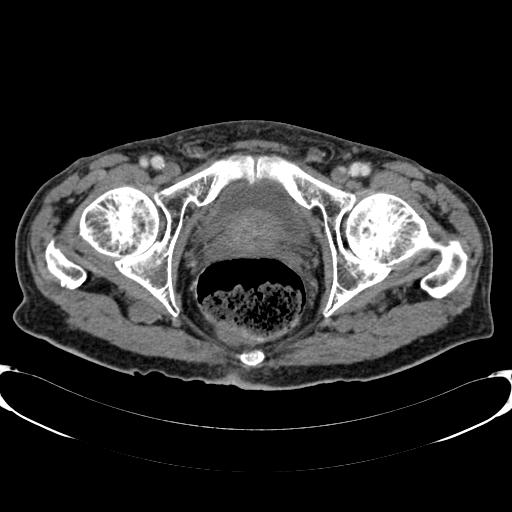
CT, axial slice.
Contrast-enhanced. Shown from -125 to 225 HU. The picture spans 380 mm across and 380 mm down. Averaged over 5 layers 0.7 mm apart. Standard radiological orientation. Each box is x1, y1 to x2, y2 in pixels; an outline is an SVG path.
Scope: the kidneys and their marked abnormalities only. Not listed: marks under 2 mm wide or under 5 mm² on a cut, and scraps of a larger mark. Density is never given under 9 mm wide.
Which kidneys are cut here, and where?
The slice lies below the level of the kidneys, by roughly 20 cm; no kidney tissue is cut.
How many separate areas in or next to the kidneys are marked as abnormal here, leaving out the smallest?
None.